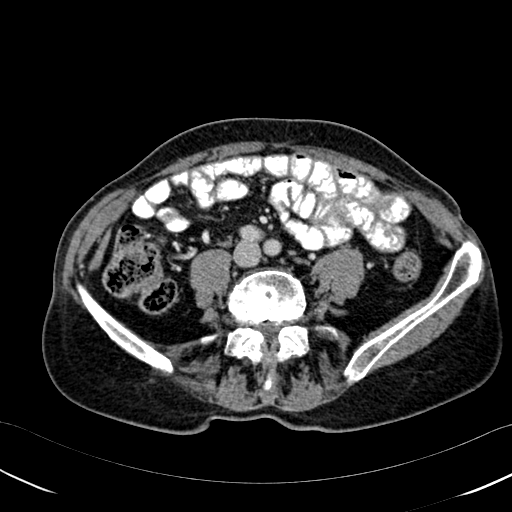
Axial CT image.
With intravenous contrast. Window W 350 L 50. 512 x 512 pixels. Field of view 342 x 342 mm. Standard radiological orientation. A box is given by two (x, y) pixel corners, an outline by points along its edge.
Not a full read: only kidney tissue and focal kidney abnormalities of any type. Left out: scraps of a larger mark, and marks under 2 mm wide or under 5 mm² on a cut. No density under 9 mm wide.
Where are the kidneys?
The slice lies below the level of the kidneys, by less than 3 cm; no kidney tissue is cut.
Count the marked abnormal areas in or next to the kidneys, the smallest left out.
None.